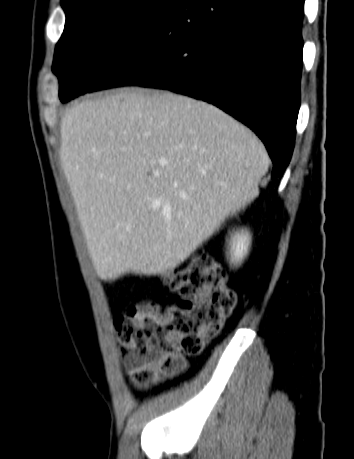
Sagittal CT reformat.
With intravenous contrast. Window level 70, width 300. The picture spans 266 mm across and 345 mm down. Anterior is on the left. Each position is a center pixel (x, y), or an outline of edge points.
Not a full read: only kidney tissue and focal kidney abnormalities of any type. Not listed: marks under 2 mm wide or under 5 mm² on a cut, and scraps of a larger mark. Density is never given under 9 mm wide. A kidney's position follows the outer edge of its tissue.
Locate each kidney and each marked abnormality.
Right kidney tissue: outline (238, 231) (248, 231) (249, 232) (251, 237) (251, 247) (243, 263) (241, 265) (234, 265) (231, 264) (228, 260) (226, 254) (226, 241) (232, 233) (235, 233).
The right kidney shows no marked focal abnormality here.